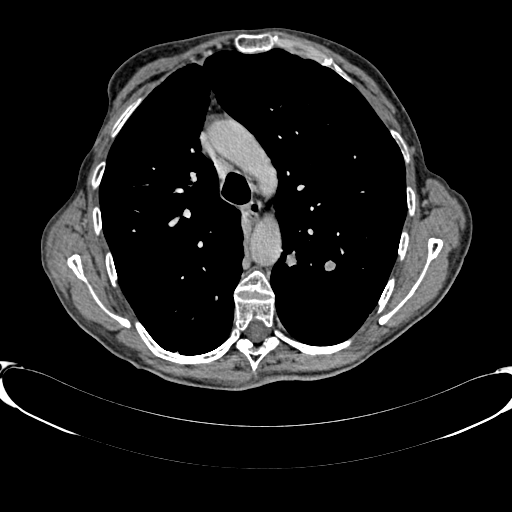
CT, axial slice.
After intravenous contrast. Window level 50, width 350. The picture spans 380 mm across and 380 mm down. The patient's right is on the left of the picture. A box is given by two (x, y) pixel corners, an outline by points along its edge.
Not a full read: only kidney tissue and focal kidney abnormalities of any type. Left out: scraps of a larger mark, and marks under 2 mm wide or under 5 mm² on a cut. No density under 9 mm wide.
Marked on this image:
No kidney is on this slice, which lies about 14 cm above the level of the kidneys.